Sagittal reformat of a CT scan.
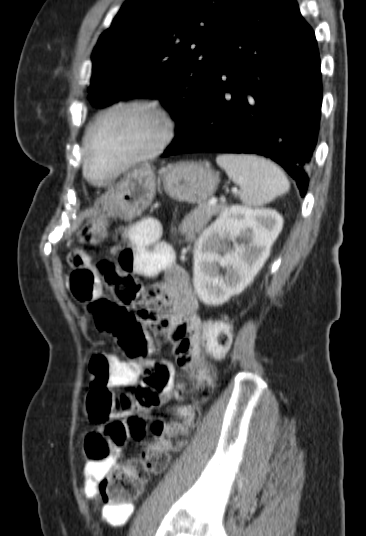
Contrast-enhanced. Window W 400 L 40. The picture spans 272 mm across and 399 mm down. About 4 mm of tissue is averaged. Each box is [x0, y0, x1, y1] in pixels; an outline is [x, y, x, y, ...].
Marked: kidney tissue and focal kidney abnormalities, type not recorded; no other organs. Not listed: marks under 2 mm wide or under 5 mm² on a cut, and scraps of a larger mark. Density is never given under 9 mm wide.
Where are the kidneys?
Left kidney tissue: [191, 203, 285, 307].
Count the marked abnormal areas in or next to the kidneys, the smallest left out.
None.
The left kidney shows no marked abnormality here.